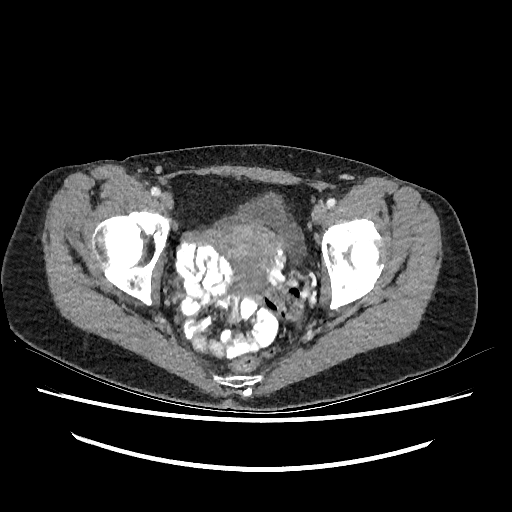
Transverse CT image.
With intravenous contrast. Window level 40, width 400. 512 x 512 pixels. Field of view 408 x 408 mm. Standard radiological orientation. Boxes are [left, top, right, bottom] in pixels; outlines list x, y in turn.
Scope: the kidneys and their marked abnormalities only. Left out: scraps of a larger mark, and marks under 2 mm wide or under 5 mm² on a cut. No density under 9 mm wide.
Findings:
No kidney is on this slice, which lies about 17 cm below the level of the kidneys.